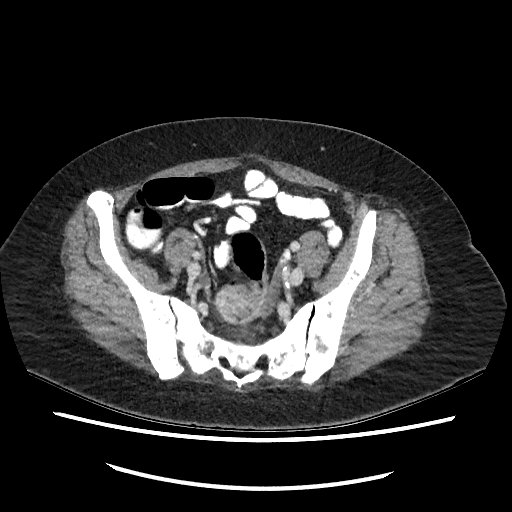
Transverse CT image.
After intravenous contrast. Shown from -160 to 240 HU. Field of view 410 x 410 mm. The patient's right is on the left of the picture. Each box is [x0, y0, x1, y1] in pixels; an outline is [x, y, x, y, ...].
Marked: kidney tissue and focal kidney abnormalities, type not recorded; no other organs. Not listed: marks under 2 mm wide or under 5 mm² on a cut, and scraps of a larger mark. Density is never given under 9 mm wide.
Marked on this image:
No kidney is on this slice, which lies about 5 cm below the level of the kidneys.